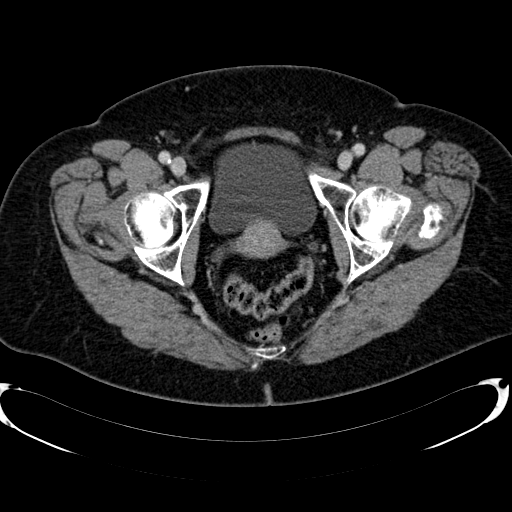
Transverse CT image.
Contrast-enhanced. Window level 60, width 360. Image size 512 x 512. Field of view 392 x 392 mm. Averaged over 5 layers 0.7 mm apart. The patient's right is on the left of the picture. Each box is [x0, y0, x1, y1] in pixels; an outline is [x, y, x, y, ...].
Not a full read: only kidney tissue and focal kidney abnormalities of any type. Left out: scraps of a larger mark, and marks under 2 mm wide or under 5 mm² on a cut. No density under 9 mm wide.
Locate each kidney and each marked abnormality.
No kidney is on this slice, which lies about 15 cm below the level of the kidneys.